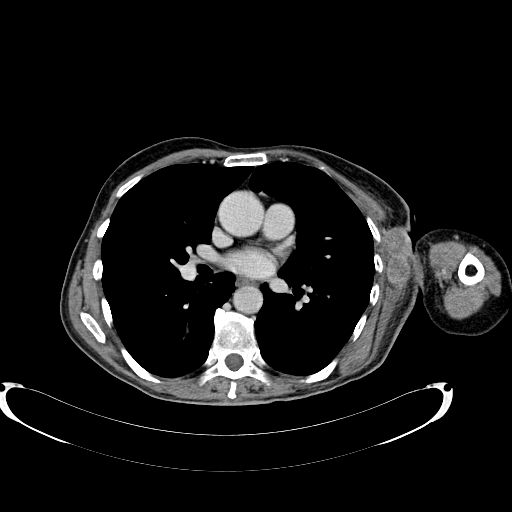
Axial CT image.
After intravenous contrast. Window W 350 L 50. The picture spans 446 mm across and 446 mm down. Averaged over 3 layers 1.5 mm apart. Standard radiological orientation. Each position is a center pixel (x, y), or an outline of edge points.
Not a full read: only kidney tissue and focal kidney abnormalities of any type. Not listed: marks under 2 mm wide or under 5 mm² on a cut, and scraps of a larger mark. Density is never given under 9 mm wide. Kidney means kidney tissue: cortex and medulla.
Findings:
This slice is roughly 15 cm above the level of the kidneys and shows no kidney.